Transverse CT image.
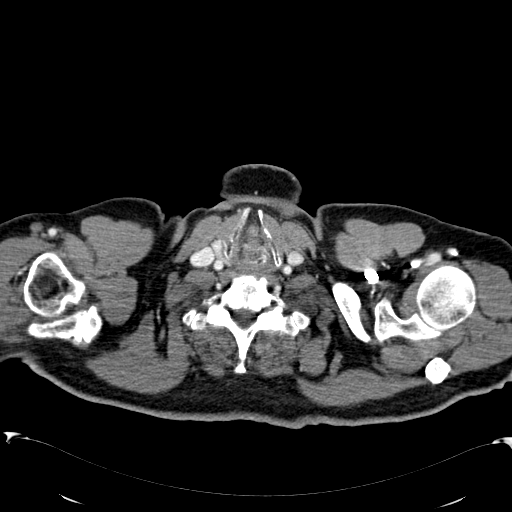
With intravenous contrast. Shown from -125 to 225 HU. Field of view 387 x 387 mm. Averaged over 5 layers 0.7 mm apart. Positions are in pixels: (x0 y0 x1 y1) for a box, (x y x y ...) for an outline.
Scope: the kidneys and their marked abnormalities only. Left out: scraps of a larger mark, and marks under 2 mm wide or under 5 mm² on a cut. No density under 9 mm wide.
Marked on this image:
This slice is about 28 cm above the level of the kidneys and shows no kidney.